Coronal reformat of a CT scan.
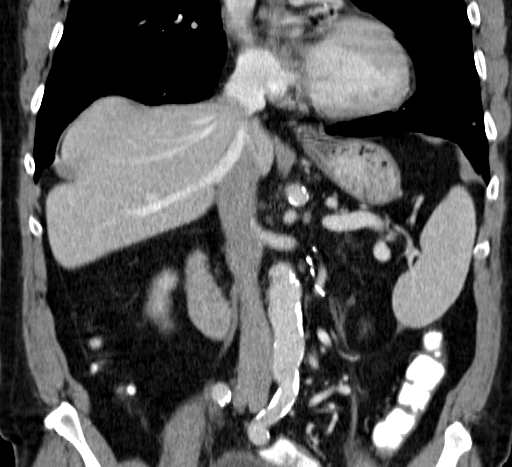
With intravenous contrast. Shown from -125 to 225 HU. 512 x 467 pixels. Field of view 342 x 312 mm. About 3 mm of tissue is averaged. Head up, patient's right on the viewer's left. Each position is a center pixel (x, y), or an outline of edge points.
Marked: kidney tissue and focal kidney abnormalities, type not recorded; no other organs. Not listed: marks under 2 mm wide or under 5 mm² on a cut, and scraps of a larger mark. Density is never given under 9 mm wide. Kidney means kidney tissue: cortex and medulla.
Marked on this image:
Right kidney tissue: outline (165, 273) (171, 273) (173, 275) (174, 283) (166, 300) (165, 320) (164, 321) (156, 321) (148, 313) (148, 302) (150, 298) (151, 289) (155, 279) (161, 274). The left kidney is not seen on this cut.
The right kidney shows no marked focal abnormality here.